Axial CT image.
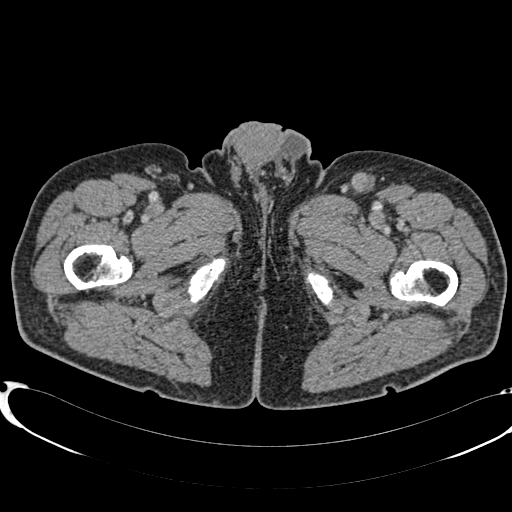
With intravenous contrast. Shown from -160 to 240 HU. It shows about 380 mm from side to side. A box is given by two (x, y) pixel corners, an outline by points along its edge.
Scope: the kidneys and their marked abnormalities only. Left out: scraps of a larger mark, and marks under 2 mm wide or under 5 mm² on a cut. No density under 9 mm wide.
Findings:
This slice is about 22 cm below the level of the kidney and shows no kidney.